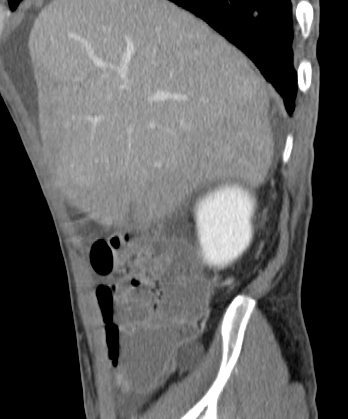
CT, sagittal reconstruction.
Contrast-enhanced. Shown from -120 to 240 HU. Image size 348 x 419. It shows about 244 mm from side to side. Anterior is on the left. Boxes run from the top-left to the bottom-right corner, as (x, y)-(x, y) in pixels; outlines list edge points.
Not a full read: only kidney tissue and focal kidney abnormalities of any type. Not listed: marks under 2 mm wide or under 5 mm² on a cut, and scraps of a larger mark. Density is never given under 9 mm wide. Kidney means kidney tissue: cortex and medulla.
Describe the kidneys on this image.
Right kidney tissue: outline (226, 186) (238, 186) (254, 198) (255, 206) (251, 219) (252, 238) (248, 246) (239, 257) (217, 266) (211, 262) (208, 262) (203, 256) (200, 242) (198, 239) (199, 236) (197, 233) (198, 224) (196, 211) (199, 202) (205, 196) (207, 196) (211, 192) (214, 192).
The right kidney shows no marked focal lesion here.